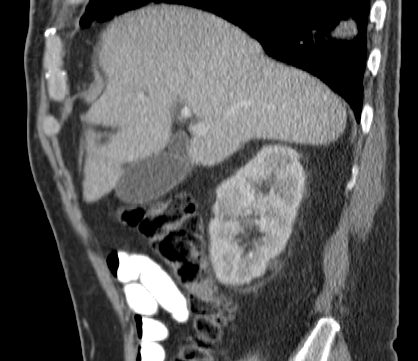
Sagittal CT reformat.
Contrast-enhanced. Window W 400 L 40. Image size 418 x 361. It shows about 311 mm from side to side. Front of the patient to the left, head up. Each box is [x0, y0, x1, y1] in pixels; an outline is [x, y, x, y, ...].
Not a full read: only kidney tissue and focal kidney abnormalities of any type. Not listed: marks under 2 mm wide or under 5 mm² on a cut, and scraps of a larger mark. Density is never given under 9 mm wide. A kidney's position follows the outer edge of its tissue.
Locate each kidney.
Right kidney tissue: outline [275, 144, 288, 145, 295, 149, 300, 154, 300, 164, 302, 165, 306, 173, 307, 191, 300, 206, 297, 209, 297, 215, 294, 221, 290, 239, 280, 253, 279, 257, 277, 259, 271, 260, 267, 264, 268, 267, 261, 276, 256, 277, 249, 283, 240, 286, 235, 286, 232, 284, 221, 284, 216, 278, 210, 253, 210, 224, 214, 217, 214, 212, 211, 209, 216, 198, 217, 187, 220, 182, 234, 175, 243, 164, 254, 157, 264, 145].
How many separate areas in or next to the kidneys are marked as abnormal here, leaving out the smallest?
Two.
Right renal focal lesion, at [225, 215, 231, 222]; only its edge is cut here.
Focal lesion of the right kidney, at [266, 258, 282, 270]; seen only at its margin on this cut.